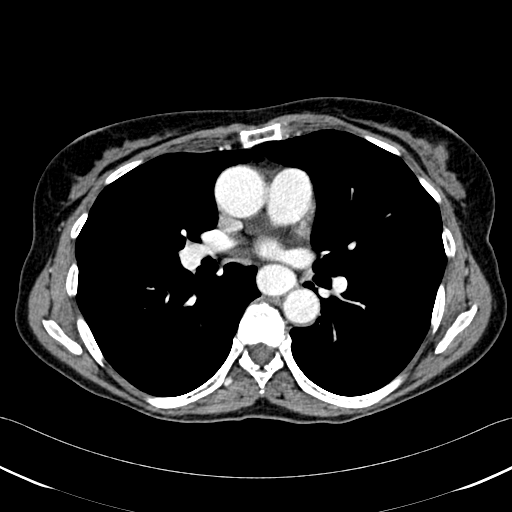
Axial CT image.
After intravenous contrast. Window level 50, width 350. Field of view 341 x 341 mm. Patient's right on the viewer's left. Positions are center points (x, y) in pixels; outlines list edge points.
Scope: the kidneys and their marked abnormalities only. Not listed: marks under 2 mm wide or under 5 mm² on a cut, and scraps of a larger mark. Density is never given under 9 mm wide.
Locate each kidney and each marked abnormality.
The slice lies above the level of the kidneys, by roughly 10 cm; no kidney tissue is cut.